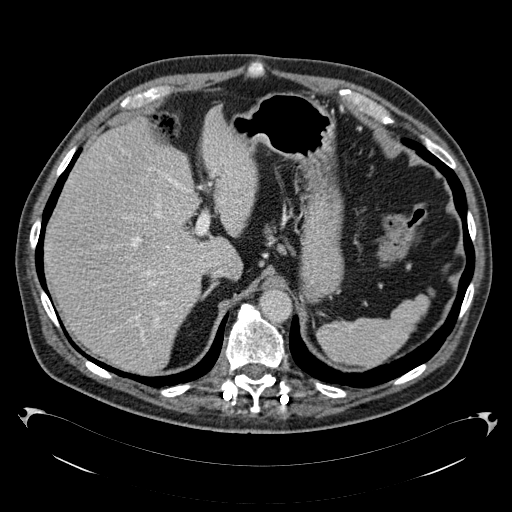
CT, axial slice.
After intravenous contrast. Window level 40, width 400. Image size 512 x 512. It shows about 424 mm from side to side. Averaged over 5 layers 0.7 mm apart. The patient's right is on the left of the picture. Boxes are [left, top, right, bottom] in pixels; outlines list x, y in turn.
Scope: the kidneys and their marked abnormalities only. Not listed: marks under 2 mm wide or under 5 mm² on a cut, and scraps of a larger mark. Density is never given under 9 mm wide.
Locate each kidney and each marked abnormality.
No kidney is on this slice, which lies less than 3 cm above the level of the kidney.